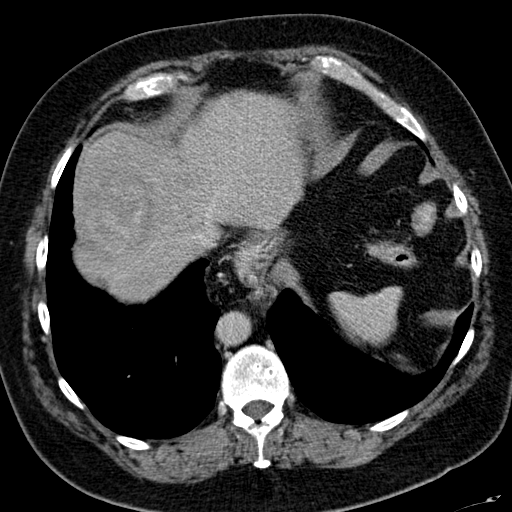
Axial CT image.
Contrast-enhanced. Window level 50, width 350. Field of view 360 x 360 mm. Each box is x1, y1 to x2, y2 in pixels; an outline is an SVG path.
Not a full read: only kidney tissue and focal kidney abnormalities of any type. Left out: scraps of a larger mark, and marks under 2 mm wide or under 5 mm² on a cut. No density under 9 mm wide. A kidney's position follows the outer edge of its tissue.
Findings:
This slice is about 4 cm above the level of the kidneys and shows no kidney.